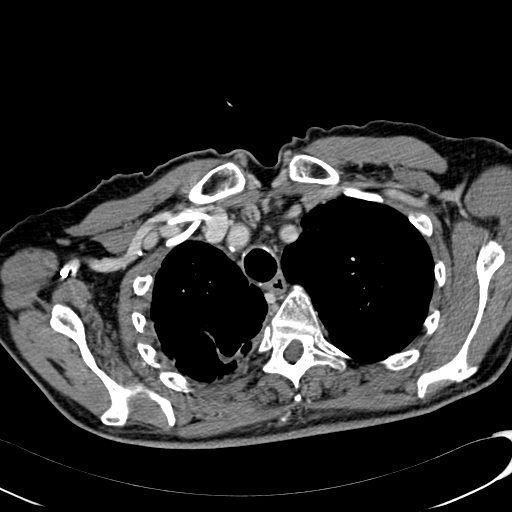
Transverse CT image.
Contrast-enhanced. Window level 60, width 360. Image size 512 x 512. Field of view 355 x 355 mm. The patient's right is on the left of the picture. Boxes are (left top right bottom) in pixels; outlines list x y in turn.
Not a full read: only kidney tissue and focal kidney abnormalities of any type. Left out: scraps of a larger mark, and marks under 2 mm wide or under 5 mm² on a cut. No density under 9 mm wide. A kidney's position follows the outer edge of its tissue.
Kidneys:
This slice is about 21 cm above the level of the kidneys and shows no kidney.